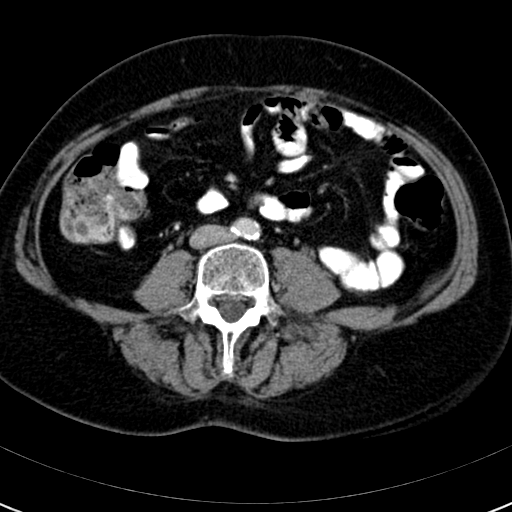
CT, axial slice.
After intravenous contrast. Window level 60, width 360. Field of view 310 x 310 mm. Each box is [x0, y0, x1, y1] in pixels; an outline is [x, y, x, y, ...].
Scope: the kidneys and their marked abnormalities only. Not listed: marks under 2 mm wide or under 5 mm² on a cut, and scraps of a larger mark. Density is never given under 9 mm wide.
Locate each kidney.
This slice is about 4 cm below the level of the kidneys and shows no kidney.
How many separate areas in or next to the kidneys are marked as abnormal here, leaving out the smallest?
None.